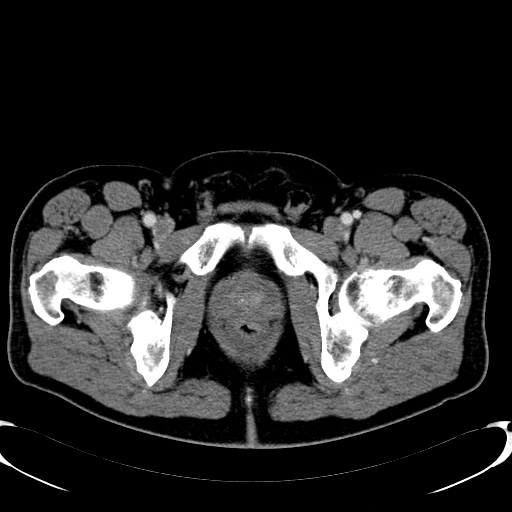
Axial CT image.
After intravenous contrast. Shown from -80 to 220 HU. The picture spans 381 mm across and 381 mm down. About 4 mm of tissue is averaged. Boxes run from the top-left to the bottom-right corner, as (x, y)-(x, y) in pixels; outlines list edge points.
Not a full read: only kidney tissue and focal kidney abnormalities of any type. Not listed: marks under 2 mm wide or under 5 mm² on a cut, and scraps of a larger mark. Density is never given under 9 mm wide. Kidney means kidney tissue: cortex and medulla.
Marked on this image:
This slice is about 22 cm below the level of the kidneys and shows no kidney.